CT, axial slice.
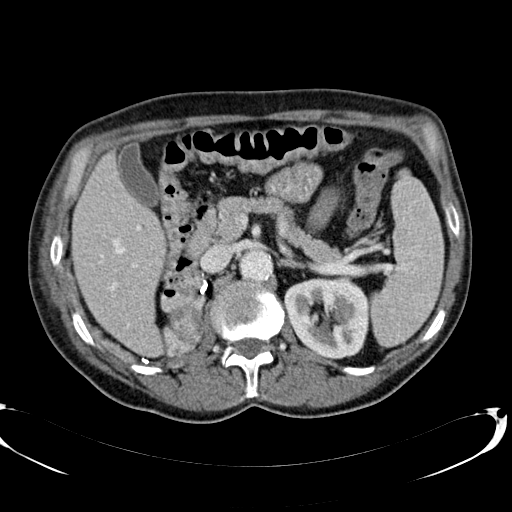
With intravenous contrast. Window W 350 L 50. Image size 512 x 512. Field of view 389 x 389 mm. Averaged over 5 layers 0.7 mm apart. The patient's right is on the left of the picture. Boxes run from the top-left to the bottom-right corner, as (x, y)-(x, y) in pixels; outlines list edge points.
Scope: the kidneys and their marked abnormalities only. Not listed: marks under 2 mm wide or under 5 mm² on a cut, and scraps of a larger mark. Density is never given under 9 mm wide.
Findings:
The right renal fossa holds no kidney. Left kidney (282, 277)-(371, 361).